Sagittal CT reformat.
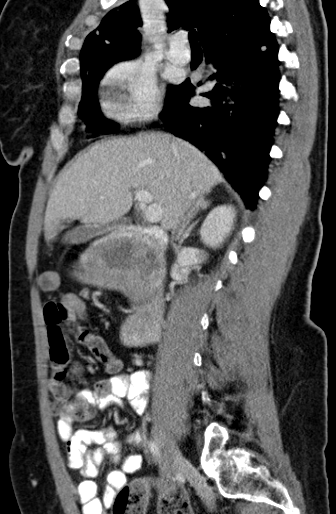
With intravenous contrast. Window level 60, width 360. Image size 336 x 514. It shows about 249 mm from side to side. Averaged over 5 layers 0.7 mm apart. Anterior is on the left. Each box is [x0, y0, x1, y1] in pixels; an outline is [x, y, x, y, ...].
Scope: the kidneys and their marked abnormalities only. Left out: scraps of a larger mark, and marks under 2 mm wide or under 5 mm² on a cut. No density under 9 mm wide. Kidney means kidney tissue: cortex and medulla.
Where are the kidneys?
Right kidney tissue: outline [221, 206, 231, 206, 235, 211, 235, 219, 232, 224, 231, 231, 225, 240, 218, 245, 209, 246, 204, 243, 201, 229, 209, 213, 214, 209].
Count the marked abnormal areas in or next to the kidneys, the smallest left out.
None.
No focal abnormality is marked in the right kidney on this image.